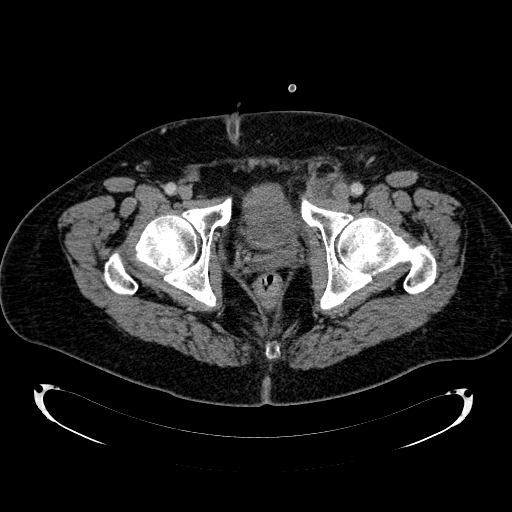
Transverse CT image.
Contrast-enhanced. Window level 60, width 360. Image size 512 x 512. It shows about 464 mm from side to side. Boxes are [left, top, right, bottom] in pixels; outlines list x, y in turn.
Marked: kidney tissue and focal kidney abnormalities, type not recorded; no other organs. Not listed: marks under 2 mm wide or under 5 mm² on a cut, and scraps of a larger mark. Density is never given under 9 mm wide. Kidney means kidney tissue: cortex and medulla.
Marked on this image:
No kidney is on this slice, which lies roughly 19 cm below the level of the kidneys.